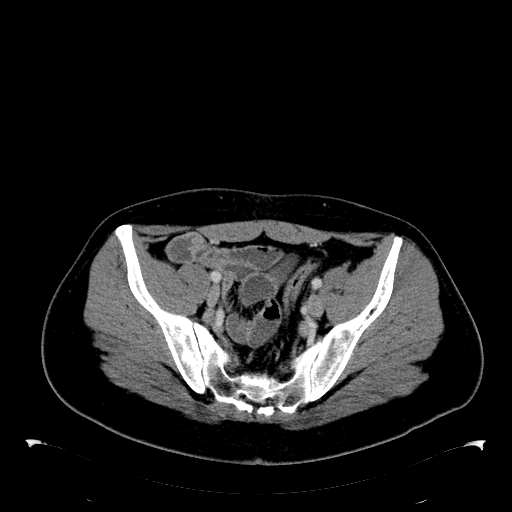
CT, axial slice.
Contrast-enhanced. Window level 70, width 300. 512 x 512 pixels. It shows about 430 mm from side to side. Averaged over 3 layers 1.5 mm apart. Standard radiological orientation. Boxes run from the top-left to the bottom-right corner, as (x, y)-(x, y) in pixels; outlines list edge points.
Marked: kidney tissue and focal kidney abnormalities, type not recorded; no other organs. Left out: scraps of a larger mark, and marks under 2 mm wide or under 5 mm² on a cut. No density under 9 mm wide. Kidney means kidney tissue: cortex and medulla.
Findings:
This slice is roughly 13 cm below the level of the kidneys and shows no kidney.